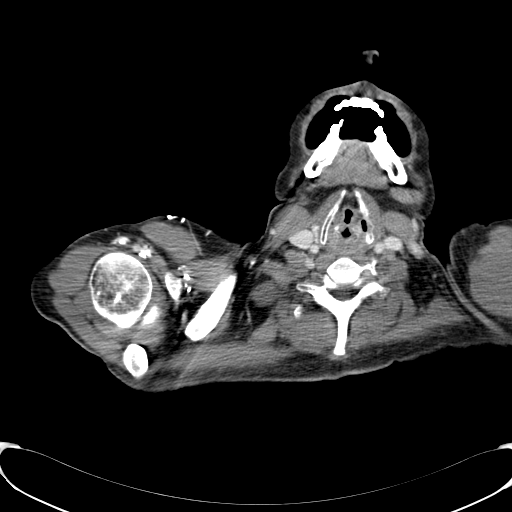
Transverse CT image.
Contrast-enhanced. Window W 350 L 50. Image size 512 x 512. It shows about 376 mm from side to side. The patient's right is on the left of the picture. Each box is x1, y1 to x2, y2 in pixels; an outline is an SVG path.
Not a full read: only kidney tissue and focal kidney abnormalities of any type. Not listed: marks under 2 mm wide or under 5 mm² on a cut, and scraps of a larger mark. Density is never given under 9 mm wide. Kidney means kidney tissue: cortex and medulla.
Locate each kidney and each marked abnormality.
The slice lies above the level of the kidneys, by roughly 28 cm; no kidney tissue is cut.